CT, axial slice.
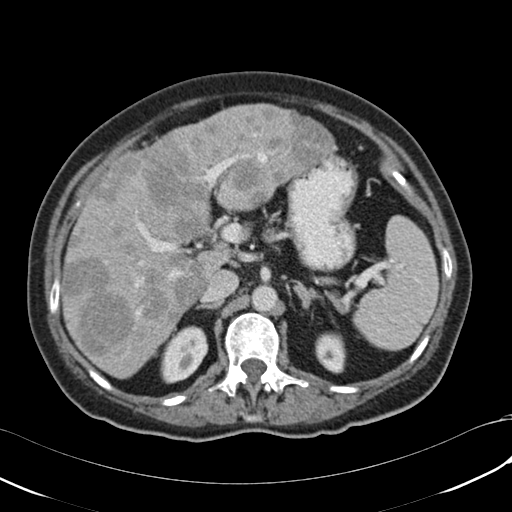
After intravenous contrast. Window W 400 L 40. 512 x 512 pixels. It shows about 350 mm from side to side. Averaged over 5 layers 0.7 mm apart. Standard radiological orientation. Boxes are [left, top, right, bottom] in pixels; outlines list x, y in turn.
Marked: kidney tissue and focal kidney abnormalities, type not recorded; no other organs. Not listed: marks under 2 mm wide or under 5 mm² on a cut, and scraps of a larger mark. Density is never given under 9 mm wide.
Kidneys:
Right kidney tissue: [159, 325, 209, 385], at the level of its upper third. The left renal parenchyma is at [315, 333, 347, 374], at the level of its upper third.
No focal abnormality is marked in either kidney on this image.